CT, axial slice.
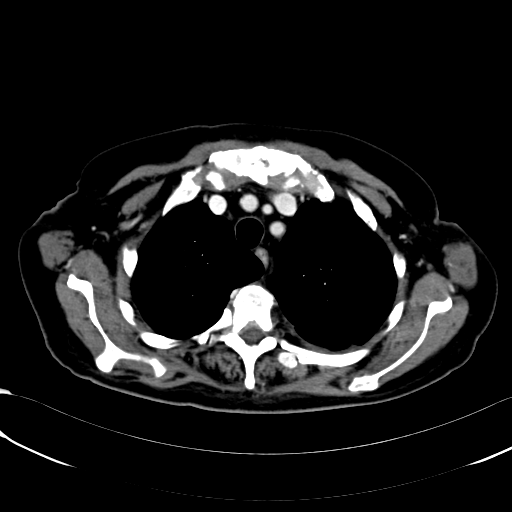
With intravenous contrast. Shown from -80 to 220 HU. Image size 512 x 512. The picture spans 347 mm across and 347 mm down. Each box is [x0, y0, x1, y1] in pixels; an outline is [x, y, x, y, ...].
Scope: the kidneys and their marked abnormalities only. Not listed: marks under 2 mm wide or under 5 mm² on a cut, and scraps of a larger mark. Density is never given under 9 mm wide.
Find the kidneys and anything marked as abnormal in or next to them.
The slice lies above the level of the kidneys, by about 18 cm; no kidney tissue is cut.